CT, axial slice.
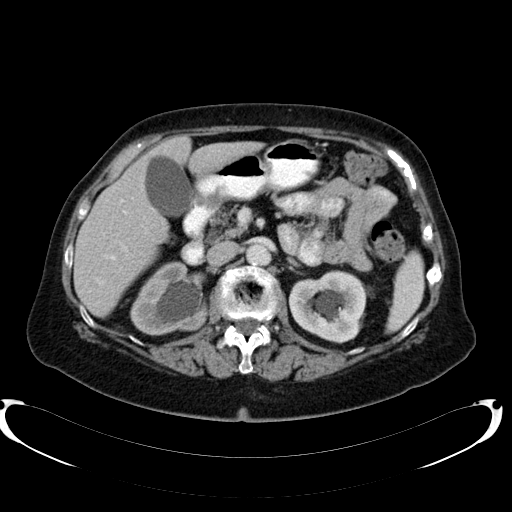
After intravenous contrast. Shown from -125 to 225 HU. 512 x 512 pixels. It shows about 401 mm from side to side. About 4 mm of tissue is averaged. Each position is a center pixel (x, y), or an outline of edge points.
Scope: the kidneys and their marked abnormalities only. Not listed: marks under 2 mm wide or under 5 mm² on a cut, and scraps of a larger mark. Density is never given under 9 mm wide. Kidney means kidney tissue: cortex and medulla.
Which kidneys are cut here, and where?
Right kidney tissue: outline (171, 263) (182, 265) (184, 264) (187, 269) (187, 277) (171, 284) (168, 287) (159, 305) (159, 310) (162, 316) (169, 321) (186, 320) (201, 307) (207, 308) (207, 315) (202, 325) (198, 329) (193, 331) (175, 330) (163, 335) (148, 334) (141, 330) (134, 320) (132, 323) (132, 305) (134, 305) (145, 283) (162, 267); the slice crosses its mid portion. Left kidney tissue: outline (335, 271) (350, 273) (351, 275) (359, 278) (360, 281) (363, 283) (366, 295) (365, 309) (363, 317) (360, 319) (360, 328) (358, 335) (352, 340) (346, 342) (329, 341) (325, 338) (319, 337) (311, 332) (306, 331) (292, 317) (290, 310) (289, 297) (292, 287) (295, 285) (296, 282) (303, 280) (317, 281) (326, 273).
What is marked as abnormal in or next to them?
No abnormality is recorded in either kidney on this cut.